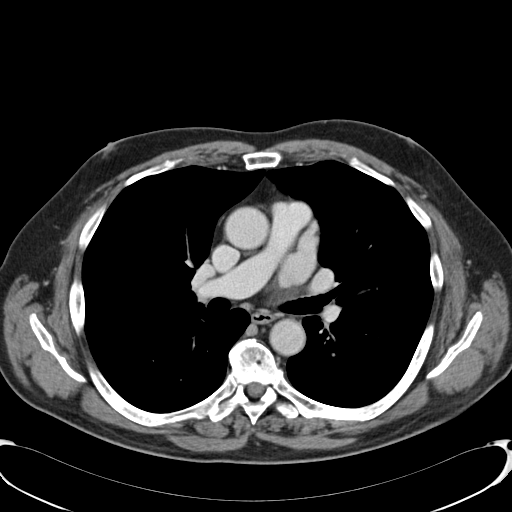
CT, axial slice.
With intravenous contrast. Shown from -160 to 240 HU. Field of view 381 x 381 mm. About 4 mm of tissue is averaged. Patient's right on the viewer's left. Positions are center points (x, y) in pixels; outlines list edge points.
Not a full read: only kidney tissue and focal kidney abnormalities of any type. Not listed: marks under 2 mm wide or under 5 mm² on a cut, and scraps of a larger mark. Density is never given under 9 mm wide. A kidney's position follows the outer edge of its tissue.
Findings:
This slice is roughly 17 cm above the level of the kidneys and shows no kidney.